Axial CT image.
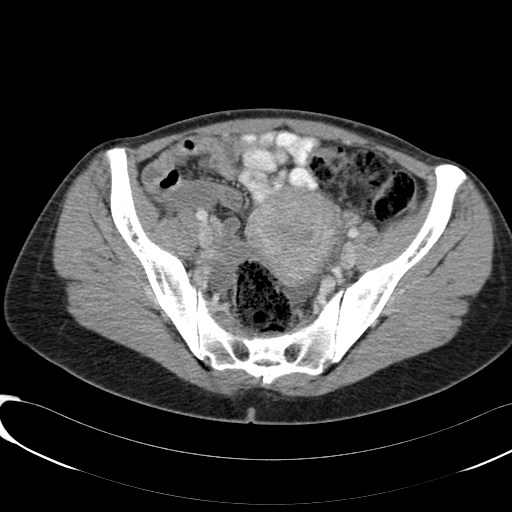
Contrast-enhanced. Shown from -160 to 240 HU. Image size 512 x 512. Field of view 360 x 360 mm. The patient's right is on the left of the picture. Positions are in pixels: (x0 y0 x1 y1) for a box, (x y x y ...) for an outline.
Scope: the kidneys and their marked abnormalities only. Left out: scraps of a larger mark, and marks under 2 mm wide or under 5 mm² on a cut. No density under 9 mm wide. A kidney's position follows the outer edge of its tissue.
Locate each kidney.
This slice is roughly 9 cm below the level of the kidneys and shows no kidney.
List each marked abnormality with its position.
None.